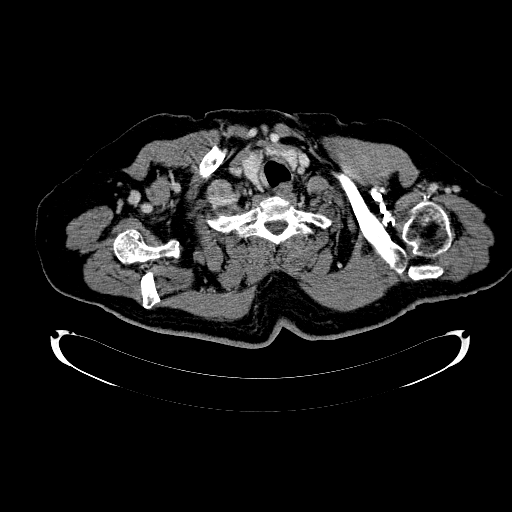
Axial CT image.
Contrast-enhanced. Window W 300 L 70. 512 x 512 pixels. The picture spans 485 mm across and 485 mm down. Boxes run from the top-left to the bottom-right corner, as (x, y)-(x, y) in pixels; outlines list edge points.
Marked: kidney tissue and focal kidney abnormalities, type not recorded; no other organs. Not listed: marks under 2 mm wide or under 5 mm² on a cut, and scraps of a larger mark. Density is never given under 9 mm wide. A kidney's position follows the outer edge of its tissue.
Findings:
This slice is about 27 cm above the level of the kidneys and shows no kidney.